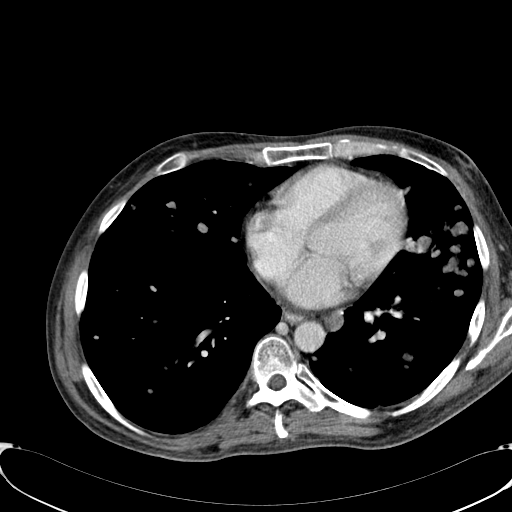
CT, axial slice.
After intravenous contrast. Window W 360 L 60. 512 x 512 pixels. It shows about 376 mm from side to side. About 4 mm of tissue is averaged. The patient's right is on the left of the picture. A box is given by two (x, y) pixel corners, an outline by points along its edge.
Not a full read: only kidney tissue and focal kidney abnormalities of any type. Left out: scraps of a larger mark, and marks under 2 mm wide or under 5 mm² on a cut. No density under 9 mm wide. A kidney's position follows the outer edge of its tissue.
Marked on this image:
No kidney is on this slice, which lies roughly 11 cm above the level of the kidneys.